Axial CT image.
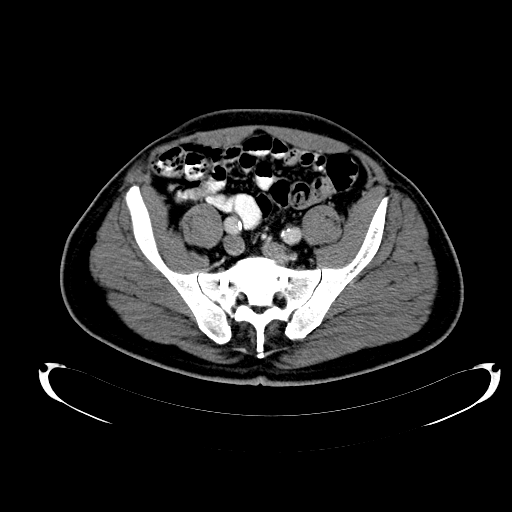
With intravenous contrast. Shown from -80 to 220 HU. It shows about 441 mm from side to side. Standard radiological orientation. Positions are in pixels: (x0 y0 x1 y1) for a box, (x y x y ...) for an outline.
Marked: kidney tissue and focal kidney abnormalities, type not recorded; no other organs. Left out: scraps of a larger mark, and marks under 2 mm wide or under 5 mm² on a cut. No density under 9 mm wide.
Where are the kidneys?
The slice lies below the level of the kidneys, by about 9 cm; no kidney tissue is cut.
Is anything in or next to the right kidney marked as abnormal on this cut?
No.
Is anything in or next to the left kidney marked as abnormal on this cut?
No.